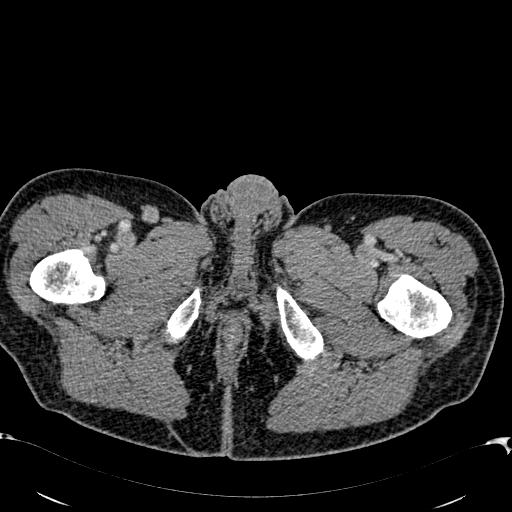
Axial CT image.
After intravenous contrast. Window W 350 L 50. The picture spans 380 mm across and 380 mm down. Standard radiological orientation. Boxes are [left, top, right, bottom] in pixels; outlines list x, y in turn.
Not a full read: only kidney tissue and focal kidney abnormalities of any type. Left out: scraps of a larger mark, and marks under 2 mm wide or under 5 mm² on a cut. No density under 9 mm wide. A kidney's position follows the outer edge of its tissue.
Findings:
The slice lies below the level of the kidneys, by roughly 17 cm; no kidney tissue is cut.